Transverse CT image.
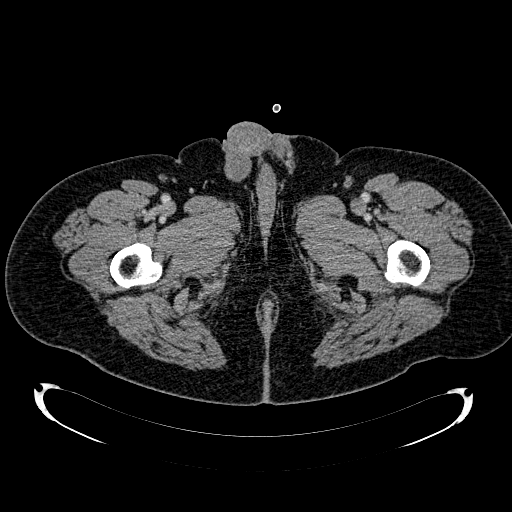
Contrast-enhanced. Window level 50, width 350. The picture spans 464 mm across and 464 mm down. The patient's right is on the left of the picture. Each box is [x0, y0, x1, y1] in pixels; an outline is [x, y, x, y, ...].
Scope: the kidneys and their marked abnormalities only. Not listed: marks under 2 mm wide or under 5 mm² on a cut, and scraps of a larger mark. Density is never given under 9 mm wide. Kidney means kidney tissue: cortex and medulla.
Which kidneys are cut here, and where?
No kidney is on this slice, which lies about 26 cm below the level of the kidneys.
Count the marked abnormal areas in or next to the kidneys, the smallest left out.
None.